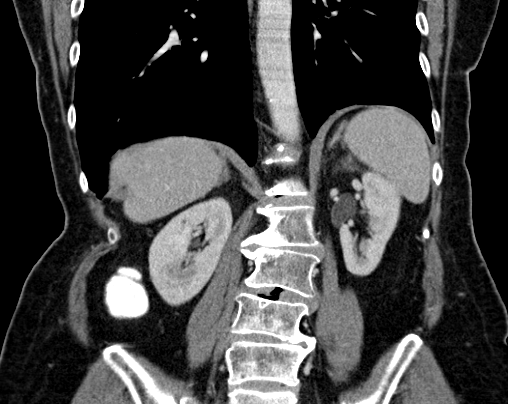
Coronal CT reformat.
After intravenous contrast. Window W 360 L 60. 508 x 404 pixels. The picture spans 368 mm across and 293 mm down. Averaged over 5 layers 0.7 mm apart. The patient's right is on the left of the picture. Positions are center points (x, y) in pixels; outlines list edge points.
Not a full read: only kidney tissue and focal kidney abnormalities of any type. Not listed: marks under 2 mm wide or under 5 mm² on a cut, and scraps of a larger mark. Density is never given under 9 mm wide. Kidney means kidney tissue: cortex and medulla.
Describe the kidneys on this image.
Right kidney tissue: outline (216, 197) (222, 197) (225, 199) (230, 207) (233, 220) (231, 233) (222, 250) (221, 259) (218, 262) (218, 266) (208, 283) (188, 303) (181, 305) (168, 304) (164, 302) (158, 295) (151, 282) (148, 263) (149, 248) (155, 237) (172, 218) (200, 202) (207, 201). Left kidney tissue: outline (364, 171) (376, 172) (396, 184) (400, 190) (400, 218) (384, 249) (381, 260) (377, 267) (368, 276) (357, 276) (352, 274) (345, 266) (343, 248) (340, 240) (340, 227) (342, 225) (347, 225) (351, 229) (351, 233) (354, 239) (354, 249) (356, 253) (359, 256) (360, 256) (362, 254) (361, 245) (368, 239) (369, 232) (371, 229) (368, 225) (368, 211) (361, 206) (363, 202) (365, 192) (361, 180) (362, 172).
Right renal lesion, at center (184, 222); smaller than 5 mm in this plane.
No lesion is recorded in the left kidney on this cut.